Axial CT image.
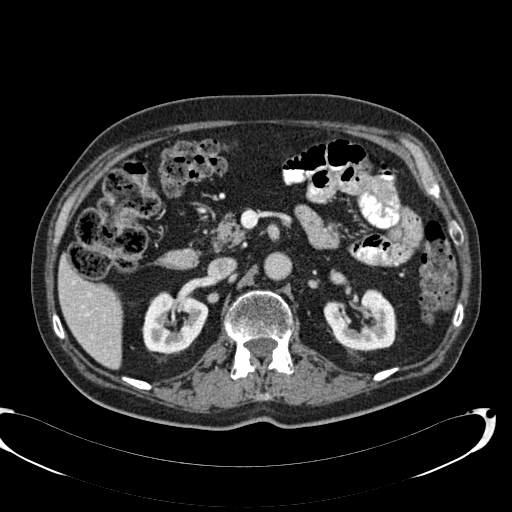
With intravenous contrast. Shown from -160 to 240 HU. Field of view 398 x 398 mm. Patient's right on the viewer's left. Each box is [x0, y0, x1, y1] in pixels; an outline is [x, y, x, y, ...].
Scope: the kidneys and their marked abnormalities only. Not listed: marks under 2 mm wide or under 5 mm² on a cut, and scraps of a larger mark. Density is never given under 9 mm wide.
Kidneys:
Right kidney tissue: [141, 290, 210, 356]. Left kidney [323, 288, 397, 351].
No lesion is recorded in either kidney on this cut.